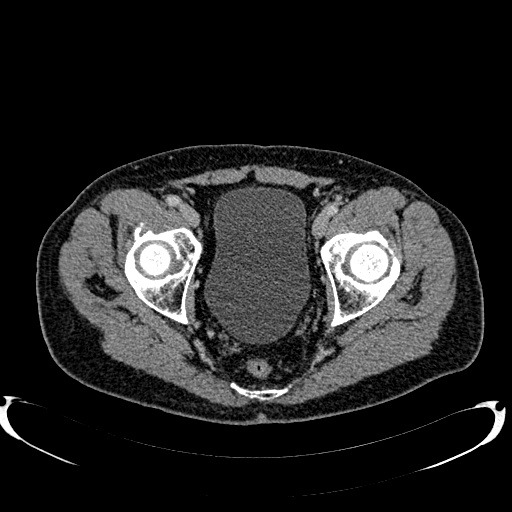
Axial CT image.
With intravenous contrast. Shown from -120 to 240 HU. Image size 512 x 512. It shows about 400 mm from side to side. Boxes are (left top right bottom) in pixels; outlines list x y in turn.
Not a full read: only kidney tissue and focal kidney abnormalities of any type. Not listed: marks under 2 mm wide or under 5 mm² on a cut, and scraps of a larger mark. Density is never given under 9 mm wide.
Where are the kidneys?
The slice lies below the level of the kidneys, by about 15 cm; no kidney tissue is cut.
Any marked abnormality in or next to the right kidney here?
No.
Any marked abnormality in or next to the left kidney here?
No.